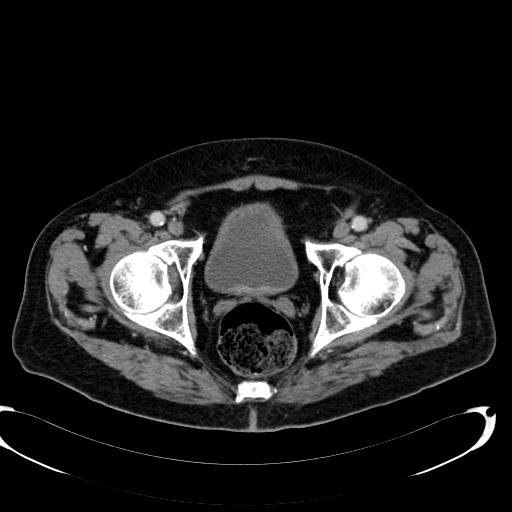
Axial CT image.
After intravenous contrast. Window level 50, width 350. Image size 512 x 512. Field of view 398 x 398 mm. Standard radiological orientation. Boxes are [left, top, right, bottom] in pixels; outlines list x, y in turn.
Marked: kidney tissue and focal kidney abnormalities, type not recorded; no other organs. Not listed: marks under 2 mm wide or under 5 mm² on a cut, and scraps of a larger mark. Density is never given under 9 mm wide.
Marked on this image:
This slice is roughly 18 cm below the level of the kidneys and shows no kidney.